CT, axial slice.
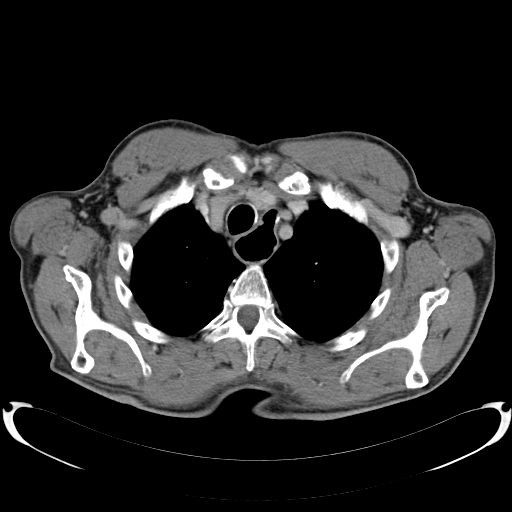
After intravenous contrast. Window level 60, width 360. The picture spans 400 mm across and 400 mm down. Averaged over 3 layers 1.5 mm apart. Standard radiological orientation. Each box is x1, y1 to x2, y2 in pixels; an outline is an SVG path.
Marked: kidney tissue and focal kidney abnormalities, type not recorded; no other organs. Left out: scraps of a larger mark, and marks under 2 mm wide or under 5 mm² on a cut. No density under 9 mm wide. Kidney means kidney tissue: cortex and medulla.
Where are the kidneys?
This slice is roughly 18 cm above the level of the kidneys and shows no kidney.
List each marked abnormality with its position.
None.